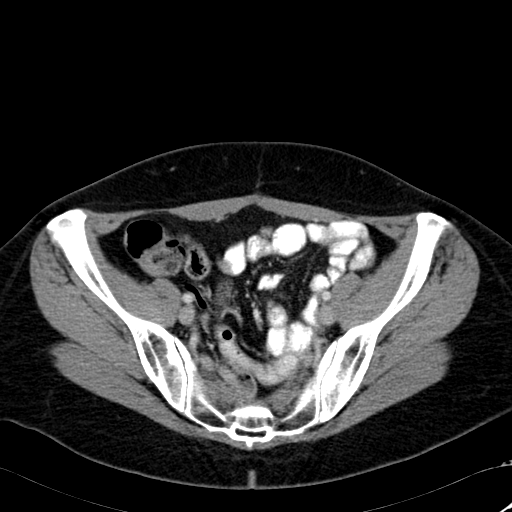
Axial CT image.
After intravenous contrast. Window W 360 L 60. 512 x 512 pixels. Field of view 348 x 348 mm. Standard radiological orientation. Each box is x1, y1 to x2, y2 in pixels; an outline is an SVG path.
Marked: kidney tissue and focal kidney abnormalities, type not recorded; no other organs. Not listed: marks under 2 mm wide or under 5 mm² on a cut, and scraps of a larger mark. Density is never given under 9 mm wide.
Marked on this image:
The slice lies below the level of the kidneys, by roughly 6 cm; no kidney tissue is cut.